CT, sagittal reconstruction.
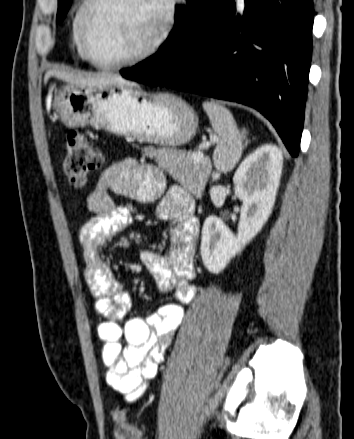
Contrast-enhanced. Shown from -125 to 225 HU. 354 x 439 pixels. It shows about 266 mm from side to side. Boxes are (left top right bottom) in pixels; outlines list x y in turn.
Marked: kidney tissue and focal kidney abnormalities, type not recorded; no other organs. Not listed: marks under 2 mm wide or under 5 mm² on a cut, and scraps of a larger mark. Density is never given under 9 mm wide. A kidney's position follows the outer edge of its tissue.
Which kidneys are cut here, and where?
The left renal parenchyma is at (198 142 286 275).
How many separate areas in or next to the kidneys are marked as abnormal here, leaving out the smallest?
None.
No focal lesion is recorded in the left kidney on this cut.